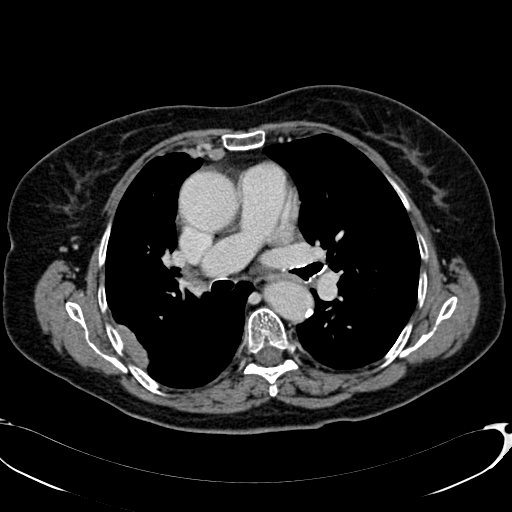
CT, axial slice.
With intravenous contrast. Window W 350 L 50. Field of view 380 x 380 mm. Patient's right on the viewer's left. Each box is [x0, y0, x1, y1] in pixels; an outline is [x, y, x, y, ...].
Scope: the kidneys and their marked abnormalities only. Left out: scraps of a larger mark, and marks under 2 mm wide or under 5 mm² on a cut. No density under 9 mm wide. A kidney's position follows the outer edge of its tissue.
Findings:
The slice lies above the level of the kidneys, by about 15 cm; no kidney tissue is cut.